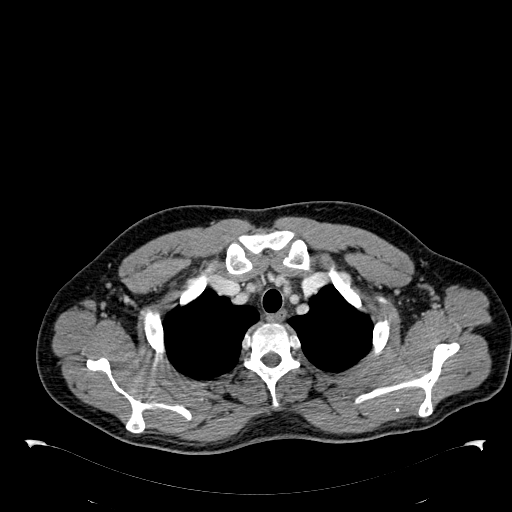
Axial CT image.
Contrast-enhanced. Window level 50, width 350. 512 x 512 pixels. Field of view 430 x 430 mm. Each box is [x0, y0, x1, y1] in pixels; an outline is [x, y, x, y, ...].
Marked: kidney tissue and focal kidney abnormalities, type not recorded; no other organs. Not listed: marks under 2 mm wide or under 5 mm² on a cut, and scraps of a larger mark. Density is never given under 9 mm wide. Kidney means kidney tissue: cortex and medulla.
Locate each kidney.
This slice is about 24 cm above the level of the kidneys and shows no kidney.
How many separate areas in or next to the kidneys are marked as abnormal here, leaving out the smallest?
None.